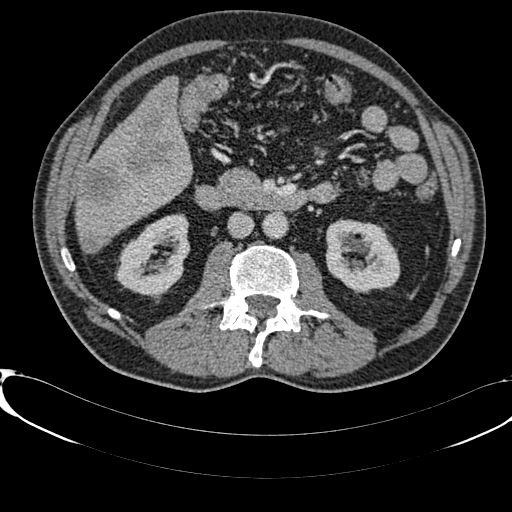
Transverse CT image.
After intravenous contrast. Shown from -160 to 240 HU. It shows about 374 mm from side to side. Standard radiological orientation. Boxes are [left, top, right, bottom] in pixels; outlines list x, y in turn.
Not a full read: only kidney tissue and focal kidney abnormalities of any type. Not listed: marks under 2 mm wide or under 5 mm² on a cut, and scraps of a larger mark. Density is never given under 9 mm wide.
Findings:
Right kidney tissue: outline [172, 215, 182, 215, 184, 218, 188, 220, 188, 235, 186, 236, 186, 240, 189, 241, 189, 254, 187, 257, 186, 253, 186, 256, 183, 258, 181, 277, 166, 293, 161, 294, 160, 296, 149, 296, 148, 294, 136, 292, 130, 287, 123, 285, 118, 278, 118, 271, 120, 264, 122, 263, 122, 253, 125, 250, 126, 246, 131, 241, 136, 240, 146, 227, 152, 225, 157, 220], cut through its lower third. Left kidney tissue: outline [338, 220, 353, 220, 354, 222, 371, 223, 372, 225, 378, 226, 380, 229, 383, 230, 383, 232, 386, 234, 387, 240, 392, 244, 394, 250, 397, 253, 400, 266, 400, 274, 393, 285, 383, 287, 382, 289, 373, 289, 370, 292, 356, 292, 355, 290, 350, 289, 346, 286, 339, 278, 335, 277, 333, 273, 329, 270, 326, 261, 327, 248, 329, 247, 329, 246, 327, 245, 327, 230, 333, 223, 337, 222].
No focal abnormality is marked in the right kidney on this image.